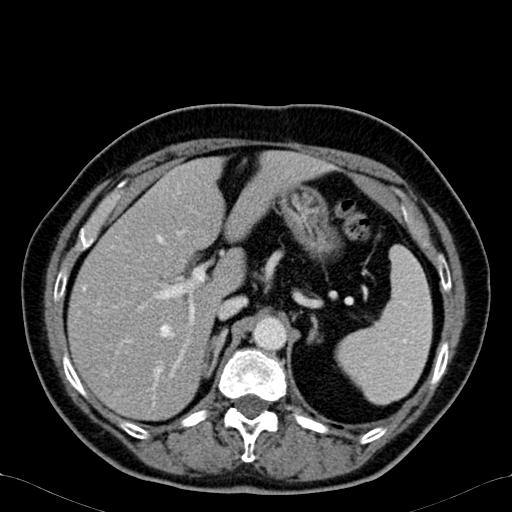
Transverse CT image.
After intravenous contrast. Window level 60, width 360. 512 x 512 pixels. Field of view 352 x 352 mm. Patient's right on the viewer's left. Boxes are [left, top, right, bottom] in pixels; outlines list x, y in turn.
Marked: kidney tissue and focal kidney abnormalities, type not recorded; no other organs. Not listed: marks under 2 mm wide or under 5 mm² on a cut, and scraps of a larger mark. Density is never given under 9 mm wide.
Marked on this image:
No kidney is on this slice, which lies less than 3 cm above the level of the kidney.